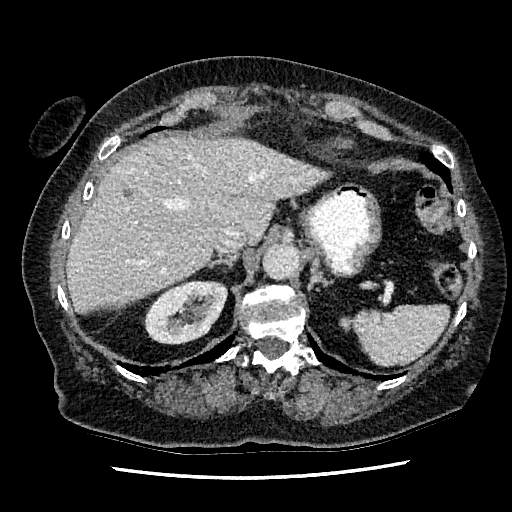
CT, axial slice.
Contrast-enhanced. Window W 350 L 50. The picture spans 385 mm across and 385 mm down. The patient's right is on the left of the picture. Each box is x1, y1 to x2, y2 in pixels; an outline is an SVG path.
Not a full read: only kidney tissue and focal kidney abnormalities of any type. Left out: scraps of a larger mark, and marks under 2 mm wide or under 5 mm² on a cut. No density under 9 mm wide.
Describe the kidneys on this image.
Right kidney tissue: outline M193 281H212L222 284L227 289V300L224 304V308L213 326L202 336L182 344L159 343L152 339L145 330V321L147 314L154 303L171 290Z. Left kidney tissue: x1=337 y1=317 x2=352 y2=333.
No focal abnormality is marked in either kidney on this image.